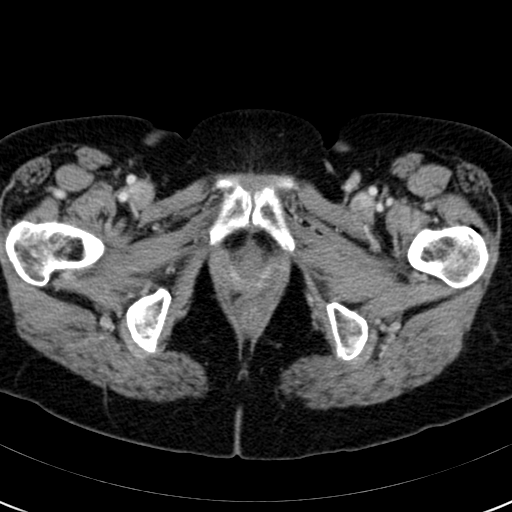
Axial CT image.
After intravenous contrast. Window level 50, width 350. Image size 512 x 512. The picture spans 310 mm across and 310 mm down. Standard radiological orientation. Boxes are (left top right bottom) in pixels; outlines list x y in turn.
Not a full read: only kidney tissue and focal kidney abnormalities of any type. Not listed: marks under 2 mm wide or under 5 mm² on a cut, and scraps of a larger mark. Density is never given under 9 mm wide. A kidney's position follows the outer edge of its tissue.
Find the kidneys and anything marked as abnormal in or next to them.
The slice lies below the level of the kidneys, by about 23 cm; no kidney tissue is cut.